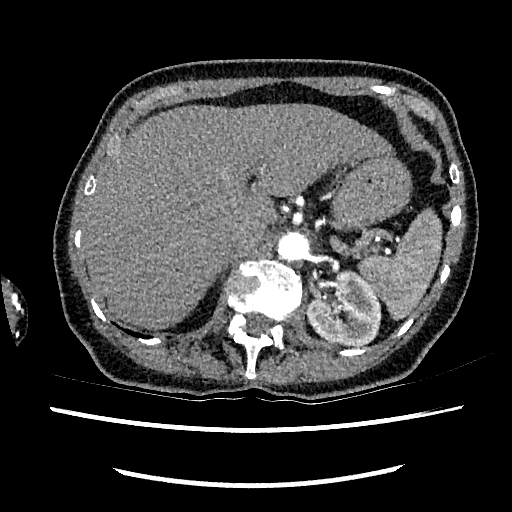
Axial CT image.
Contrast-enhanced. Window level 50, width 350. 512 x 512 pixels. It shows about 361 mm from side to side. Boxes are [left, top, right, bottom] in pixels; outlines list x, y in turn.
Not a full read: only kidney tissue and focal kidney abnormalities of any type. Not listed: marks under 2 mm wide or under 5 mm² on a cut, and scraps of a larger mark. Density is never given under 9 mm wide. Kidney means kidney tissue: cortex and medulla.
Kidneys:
No right kidney on this image. Left kidney tissue: [306, 268, 382, 347]; the slice crosses its middle third.
No focal abnormality is marked in the left kidney on this image.